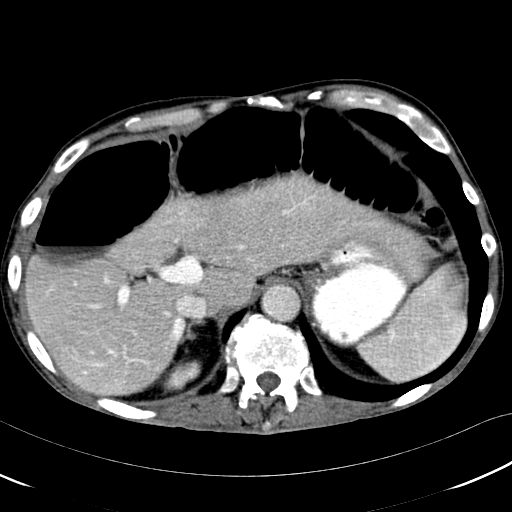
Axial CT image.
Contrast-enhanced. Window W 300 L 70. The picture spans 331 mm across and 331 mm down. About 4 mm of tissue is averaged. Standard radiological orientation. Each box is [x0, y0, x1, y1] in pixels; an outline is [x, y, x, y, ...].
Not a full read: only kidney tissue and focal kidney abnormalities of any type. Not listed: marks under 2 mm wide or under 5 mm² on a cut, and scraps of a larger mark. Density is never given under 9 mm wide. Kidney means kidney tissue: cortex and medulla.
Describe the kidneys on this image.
Right kidney tissue: outline [191, 362, 198, 363, 199, 365, 198, 374, 182, 387, 180, 388, 170, 388, 167, 385, 167, 381, 169, 377, 176, 371, 181, 371, 186, 368, 188, 364], cut through its upper third. The left kidney is not seen on this cut.
No focal abnormality is marked in the right kidney on this image.